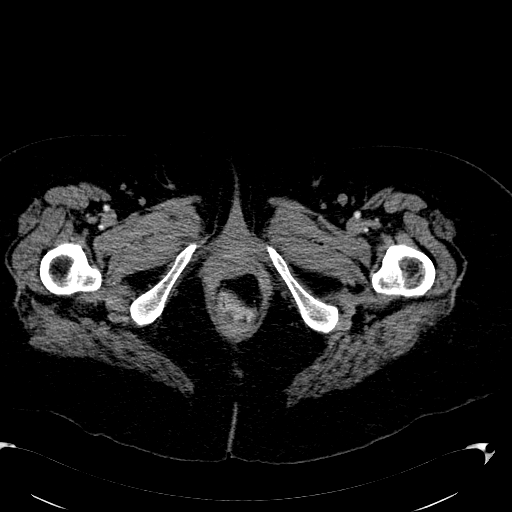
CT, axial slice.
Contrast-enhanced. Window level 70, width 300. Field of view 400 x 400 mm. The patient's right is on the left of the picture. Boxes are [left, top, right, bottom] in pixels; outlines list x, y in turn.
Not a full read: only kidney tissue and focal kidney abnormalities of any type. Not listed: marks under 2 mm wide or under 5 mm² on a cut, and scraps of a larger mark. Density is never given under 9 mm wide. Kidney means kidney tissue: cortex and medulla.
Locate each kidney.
No kidney is on this slice, which lies roughly 23 cm below the level of the kidneys.
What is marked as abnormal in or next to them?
None.